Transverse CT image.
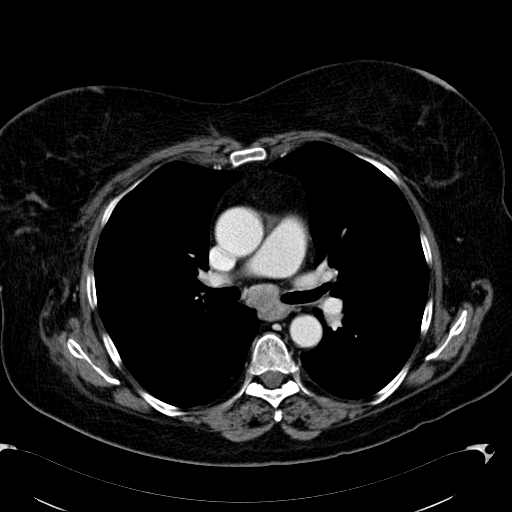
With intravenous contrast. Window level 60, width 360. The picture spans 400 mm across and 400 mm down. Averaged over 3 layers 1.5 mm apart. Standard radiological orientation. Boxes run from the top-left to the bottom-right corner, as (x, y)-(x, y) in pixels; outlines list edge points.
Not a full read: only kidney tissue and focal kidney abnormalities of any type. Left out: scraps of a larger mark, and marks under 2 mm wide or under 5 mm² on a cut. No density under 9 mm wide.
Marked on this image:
The slice lies above the level of the kidneys, by roughly 13 cm; no kidney tissue is cut.